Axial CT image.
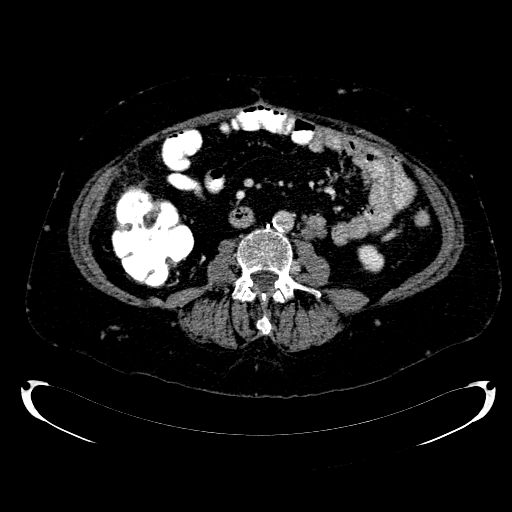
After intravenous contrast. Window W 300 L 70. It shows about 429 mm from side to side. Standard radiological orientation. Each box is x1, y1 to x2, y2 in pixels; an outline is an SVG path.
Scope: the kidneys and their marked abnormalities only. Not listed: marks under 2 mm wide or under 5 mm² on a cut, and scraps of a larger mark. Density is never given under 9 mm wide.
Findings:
No right kidney on this image. The left renal parenchyma is at x1=355 y1=243 x2=387 y2=275, cut through its lower pole.